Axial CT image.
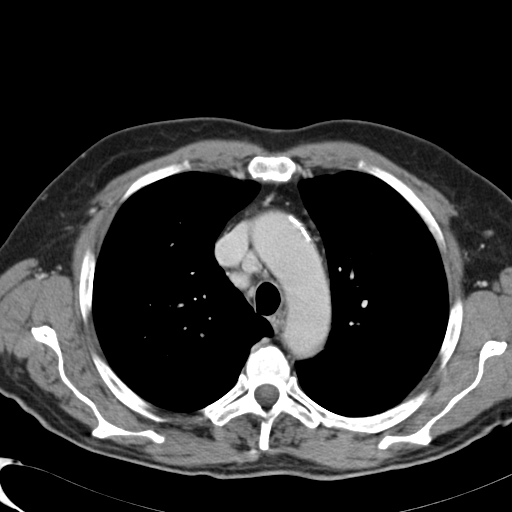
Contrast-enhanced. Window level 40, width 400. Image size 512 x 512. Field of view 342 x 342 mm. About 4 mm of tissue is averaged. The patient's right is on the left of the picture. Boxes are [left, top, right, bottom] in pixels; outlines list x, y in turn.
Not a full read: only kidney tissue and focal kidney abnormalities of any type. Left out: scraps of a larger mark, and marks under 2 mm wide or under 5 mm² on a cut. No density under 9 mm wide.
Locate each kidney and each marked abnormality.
No kidney is on this slice, which lies roughly 20 cm above the level of the kidneys.